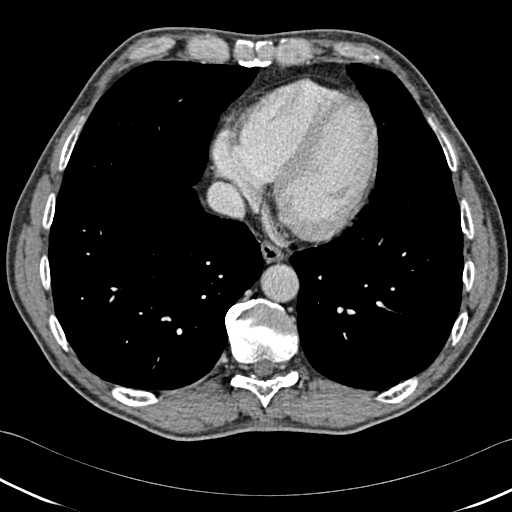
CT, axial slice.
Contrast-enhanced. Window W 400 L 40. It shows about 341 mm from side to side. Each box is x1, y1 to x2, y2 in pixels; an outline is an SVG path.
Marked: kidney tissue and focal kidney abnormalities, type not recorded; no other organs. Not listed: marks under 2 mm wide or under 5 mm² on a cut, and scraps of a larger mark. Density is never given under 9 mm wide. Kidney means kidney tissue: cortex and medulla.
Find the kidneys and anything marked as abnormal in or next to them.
This slice is about 5 cm above the level of the kidneys and shows no kidney.